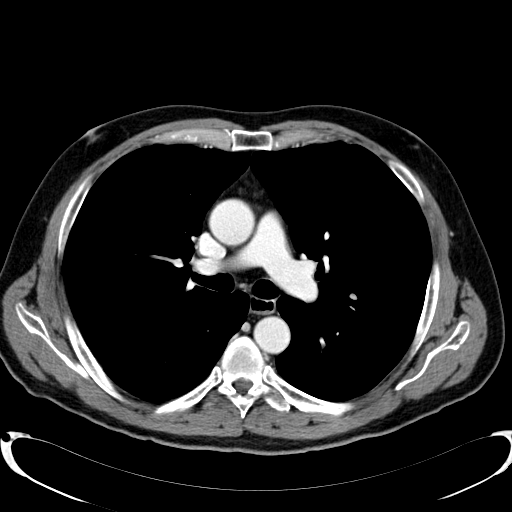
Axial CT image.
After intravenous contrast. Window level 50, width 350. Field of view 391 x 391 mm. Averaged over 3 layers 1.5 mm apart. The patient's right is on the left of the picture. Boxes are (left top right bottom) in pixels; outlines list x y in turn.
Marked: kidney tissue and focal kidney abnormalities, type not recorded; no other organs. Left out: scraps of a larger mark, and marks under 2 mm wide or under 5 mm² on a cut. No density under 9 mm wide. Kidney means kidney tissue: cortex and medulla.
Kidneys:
This slice is about 19 cm above the level of the kidney and shows no kidney.